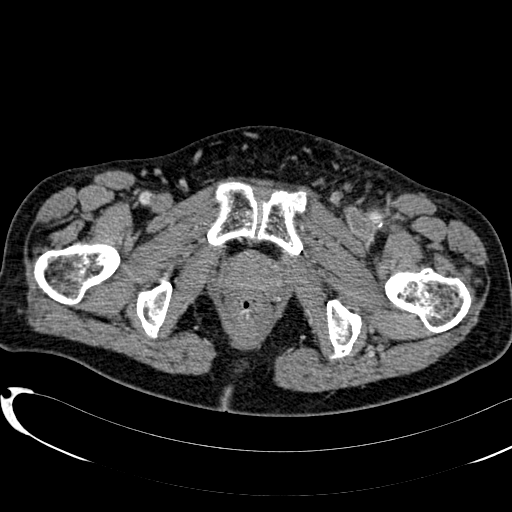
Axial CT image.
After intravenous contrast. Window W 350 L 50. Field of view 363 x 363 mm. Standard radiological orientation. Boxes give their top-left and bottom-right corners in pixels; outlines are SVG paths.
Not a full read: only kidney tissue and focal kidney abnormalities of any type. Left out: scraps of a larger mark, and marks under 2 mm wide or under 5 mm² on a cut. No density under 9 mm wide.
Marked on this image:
No kidney is on this slice, which lies roughly 15 cm below the level of the kidneys.